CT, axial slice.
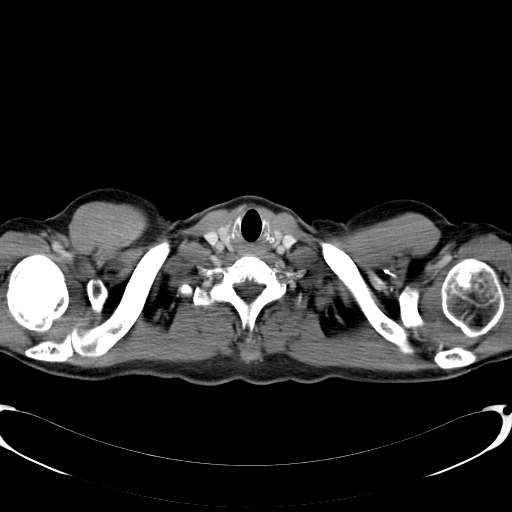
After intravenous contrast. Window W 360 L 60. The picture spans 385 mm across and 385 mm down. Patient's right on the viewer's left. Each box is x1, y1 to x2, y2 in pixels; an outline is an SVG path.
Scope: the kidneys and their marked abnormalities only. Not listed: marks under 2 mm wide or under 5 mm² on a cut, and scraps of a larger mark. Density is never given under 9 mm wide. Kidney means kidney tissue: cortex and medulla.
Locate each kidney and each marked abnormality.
This slice is about 33 cm above the level of the kidneys and shows no kidney.